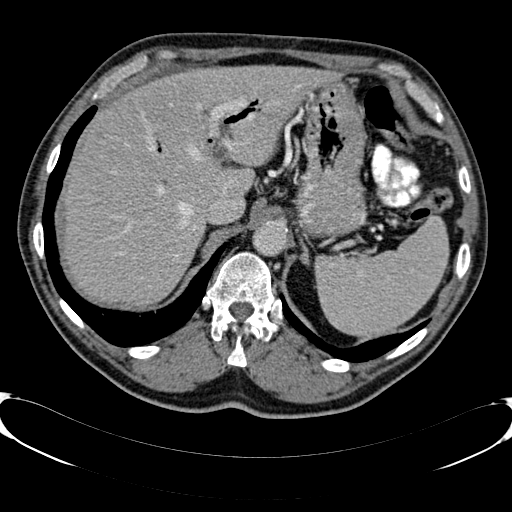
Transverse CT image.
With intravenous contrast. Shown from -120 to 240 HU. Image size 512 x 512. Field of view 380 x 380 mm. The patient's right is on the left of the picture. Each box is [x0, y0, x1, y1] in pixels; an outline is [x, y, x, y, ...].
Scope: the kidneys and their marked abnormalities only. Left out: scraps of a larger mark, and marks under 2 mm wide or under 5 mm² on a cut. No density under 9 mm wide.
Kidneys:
The slice lies above the level of the kidneys, by less than 3 cm; no kidney tissue is cut.